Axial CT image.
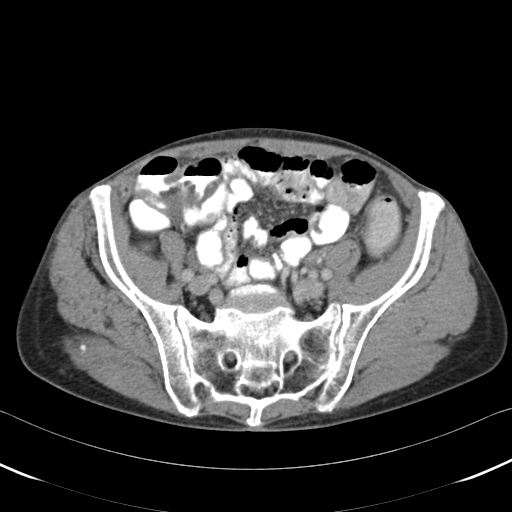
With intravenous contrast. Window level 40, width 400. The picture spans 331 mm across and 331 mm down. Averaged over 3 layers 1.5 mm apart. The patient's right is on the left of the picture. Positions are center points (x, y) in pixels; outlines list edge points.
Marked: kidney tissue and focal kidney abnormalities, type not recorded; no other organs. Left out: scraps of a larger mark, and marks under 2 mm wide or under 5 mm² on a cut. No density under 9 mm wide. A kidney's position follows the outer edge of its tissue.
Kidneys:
This slice is roughly 3 cm below the level of the kidneys and shows no kidney.